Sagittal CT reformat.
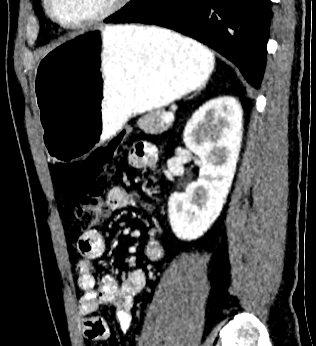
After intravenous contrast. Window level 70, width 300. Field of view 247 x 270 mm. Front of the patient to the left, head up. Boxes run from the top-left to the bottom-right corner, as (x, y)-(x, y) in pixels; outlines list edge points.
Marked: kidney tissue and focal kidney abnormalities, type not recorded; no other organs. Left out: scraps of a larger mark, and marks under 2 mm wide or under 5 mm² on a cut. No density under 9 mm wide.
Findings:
Left kidney tissue: outline (223, 95) (229, 95) (237, 98) (242, 110) (242, 146) (241, 153) (238, 158) (238, 166) (230, 180) (226, 200) (218, 217) (203, 235) (194, 239) (185, 240) (173, 232) (167, 207) (168, 201) (173, 192) (183, 192) (187, 186) (197, 177) (200, 170) (201, 157) (190, 151) (185, 146) (183, 140) (183, 131) (185, 125) (197, 109) (206, 101).
No focal abnormality is recorded in the left kidney on this cut.